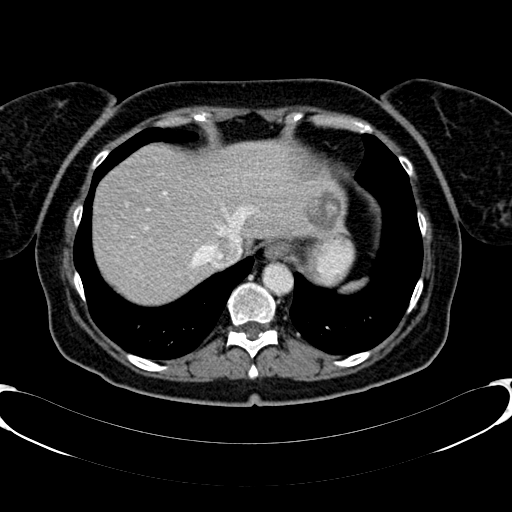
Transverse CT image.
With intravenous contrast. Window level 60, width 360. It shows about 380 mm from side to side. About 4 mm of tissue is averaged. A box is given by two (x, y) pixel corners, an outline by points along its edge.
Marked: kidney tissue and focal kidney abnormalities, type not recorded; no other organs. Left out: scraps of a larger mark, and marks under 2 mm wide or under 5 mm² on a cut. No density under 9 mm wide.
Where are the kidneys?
The slice lies above the level of the kidney, by about 6 cm; no kidney tissue is cut.
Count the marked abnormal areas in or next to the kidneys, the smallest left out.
None.